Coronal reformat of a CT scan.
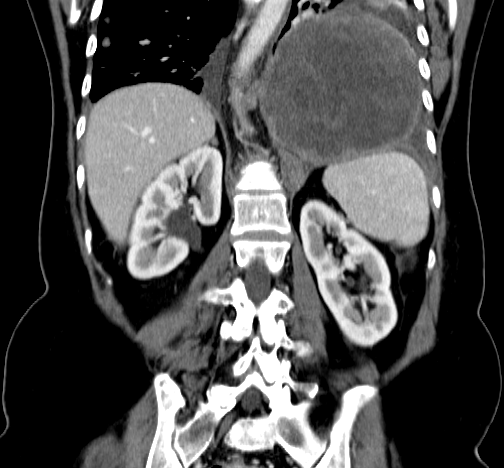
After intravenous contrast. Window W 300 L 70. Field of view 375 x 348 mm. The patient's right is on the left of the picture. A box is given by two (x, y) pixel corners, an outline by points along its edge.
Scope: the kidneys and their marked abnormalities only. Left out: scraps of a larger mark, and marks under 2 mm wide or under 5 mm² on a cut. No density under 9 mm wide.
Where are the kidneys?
Right kidney tissue: outline (205, 146) (217, 149) (222, 157) (222, 194) (221, 212) (219, 220) (213, 226) (203, 226) (195, 214) (195, 206) (200, 199) (202, 193) (202, 189) (200, 185) (202, 176) (200, 173) (196, 172) (193, 176) (179, 185) (175, 194) (175, 201) (172, 206) (173, 210) (168, 218) (163, 222) (162, 227) (157, 228) (155, 230) (155, 235) (160, 241) (156, 242) (152, 246) (152, 248) (155, 249) (162, 243) (169, 242) (172, 240) (183, 240) (188, 244) (189, 247) (187, 256) (182, 261) (181, 264) (167, 274) (145, 280) (135, 279) (130, 273) (127, 260) (129, 257) (130, 237) (135, 213) (141, 198) (150, 184) (164, 169) (173, 164) (178, 164) (182, 158) (193, 151). Left kidney tissue: outline (311, 201) (324, 202) (327, 206) (332, 208) (344, 220) (349, 228) (355, 230) (365, 239) (371, 242) (383, 256) (386, 262) (391, 280) (392, 296) (396, 304) (398, 318) (392, 331) (375, 345) (359, 345) (348, 337) (342, 331) (319, 290) (316, 272) (307, 259) (300, 232) (300, 216) (302, 207).
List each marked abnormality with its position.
No focal abnormality is marked in either kidney on this image.